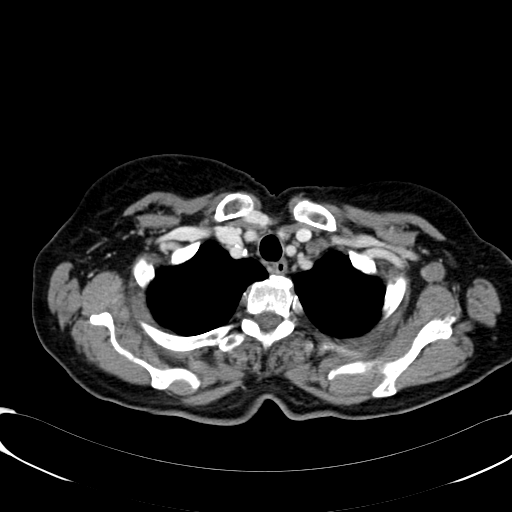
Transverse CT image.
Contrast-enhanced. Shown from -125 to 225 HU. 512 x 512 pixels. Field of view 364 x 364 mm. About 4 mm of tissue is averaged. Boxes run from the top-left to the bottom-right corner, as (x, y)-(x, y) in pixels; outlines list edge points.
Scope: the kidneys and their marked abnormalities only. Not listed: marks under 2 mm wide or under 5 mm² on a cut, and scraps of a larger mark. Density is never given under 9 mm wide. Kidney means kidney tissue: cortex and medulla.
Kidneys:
This slice is about 26 cm above the level of the kidneys and shows no kidney.